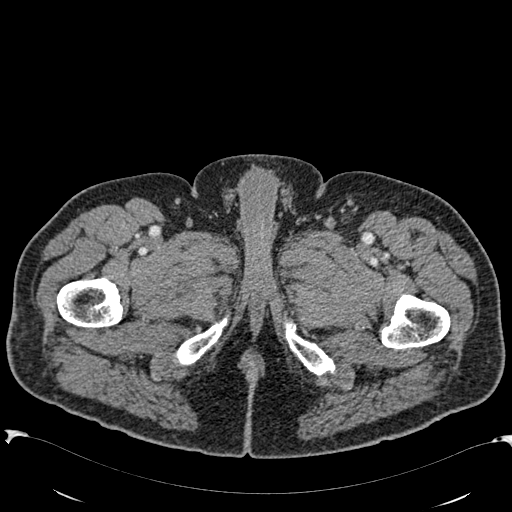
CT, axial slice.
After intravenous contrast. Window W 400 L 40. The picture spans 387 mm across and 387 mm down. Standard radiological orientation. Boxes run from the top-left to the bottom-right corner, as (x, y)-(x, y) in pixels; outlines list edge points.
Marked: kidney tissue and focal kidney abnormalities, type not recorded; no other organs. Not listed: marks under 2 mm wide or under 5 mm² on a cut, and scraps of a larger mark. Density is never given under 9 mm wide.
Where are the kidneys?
The slice lies below the level of the kidneys, by about 24 cm; no kidney tissue is cut.
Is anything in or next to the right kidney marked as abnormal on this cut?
No.
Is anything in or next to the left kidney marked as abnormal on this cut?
No.